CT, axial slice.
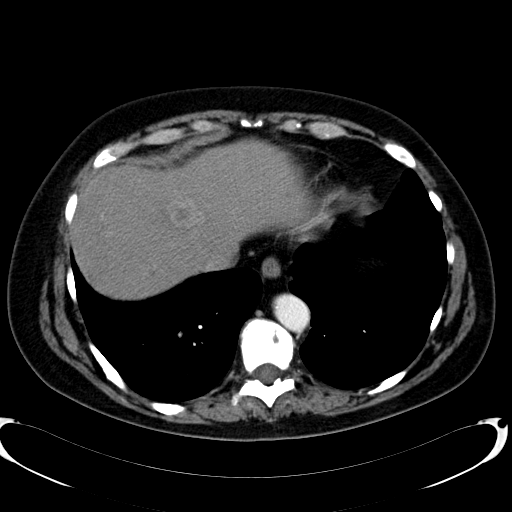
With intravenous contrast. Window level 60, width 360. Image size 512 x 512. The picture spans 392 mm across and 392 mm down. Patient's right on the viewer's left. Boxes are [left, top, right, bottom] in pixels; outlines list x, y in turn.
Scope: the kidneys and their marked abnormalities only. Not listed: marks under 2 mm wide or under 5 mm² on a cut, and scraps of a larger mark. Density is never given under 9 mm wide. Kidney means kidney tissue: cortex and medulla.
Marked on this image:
No kidney is on this slice, which lies roughly 7 cm above the level of the kidneys.